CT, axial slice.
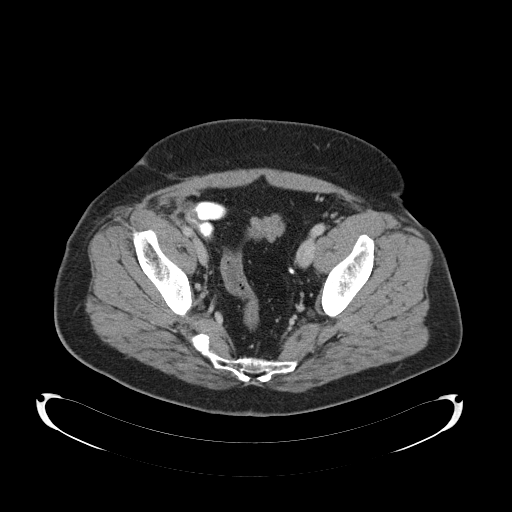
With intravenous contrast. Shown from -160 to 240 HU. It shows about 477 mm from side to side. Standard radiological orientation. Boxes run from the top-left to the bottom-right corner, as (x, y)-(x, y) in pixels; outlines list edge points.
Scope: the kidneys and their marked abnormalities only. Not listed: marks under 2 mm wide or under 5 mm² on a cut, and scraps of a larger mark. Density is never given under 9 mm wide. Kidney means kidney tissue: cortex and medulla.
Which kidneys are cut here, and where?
The slice lies below the level of the kidneys, by about 15 cm; no kidney tissue is cut.
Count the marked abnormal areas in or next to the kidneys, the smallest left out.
None.